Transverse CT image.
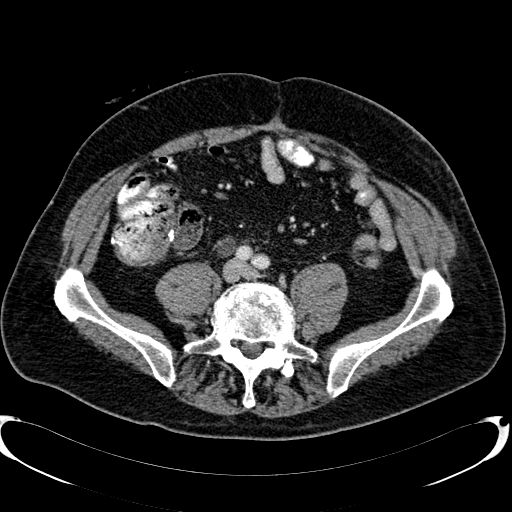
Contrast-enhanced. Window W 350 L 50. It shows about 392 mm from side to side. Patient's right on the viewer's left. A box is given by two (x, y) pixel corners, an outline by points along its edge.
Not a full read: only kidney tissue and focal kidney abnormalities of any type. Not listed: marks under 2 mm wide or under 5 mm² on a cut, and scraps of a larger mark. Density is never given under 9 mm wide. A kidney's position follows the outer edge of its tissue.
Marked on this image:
No kidney is on this slice, which lies about 3 cm below the level of the kidneys.